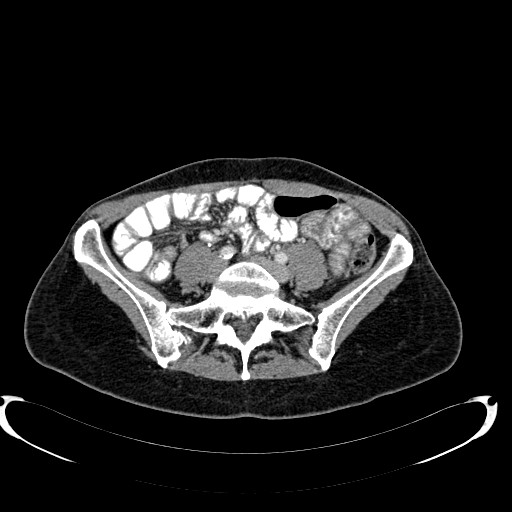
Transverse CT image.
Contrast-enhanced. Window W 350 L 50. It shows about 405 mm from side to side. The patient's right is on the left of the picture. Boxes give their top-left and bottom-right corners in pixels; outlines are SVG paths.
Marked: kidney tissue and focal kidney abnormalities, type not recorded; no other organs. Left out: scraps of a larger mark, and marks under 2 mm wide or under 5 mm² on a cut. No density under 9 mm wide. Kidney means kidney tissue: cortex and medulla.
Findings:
The slice lies below the level of the kidney, by roughly 6 cm; no kidney tissue is cut.